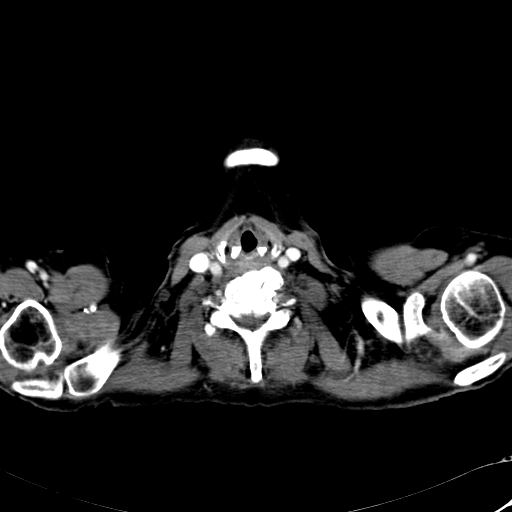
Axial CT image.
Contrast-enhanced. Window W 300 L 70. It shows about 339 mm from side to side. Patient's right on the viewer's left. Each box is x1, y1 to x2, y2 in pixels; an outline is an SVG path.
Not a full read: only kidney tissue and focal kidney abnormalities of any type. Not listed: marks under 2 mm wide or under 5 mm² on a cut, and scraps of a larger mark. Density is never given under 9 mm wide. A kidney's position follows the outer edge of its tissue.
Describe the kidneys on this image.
The slice lies above the level of the kidney, by about 29 cm; no kidney tissue is cut.